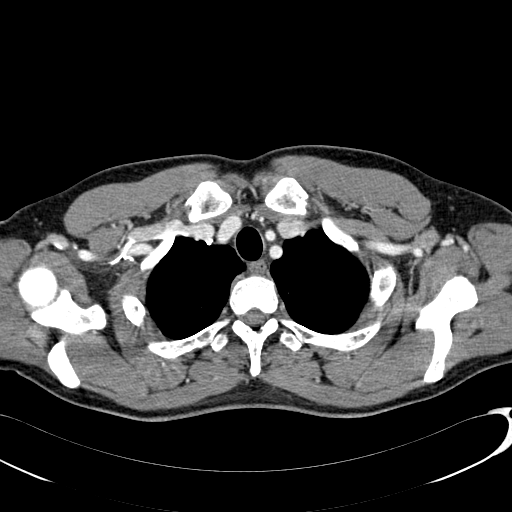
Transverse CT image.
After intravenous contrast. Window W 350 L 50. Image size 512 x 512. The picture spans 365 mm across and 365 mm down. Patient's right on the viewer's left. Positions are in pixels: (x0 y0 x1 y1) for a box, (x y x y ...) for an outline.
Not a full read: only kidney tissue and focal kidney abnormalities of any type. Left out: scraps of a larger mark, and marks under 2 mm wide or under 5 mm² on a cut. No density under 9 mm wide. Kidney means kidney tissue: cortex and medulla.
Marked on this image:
No kidney is on this slice, which lies about 26 cm above the level of the kidneys.